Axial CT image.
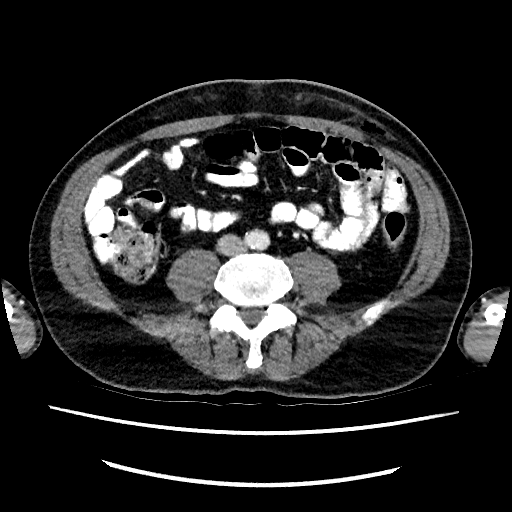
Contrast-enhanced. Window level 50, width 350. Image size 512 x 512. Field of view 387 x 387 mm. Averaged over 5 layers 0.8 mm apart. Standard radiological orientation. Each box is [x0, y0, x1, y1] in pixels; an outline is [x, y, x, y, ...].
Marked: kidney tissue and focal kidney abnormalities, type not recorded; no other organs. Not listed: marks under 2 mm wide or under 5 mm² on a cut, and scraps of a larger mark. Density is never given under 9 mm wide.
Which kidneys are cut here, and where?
No kidney is on this slice, which lies about 3 cm below the level of the kidney.
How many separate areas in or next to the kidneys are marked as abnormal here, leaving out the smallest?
None.